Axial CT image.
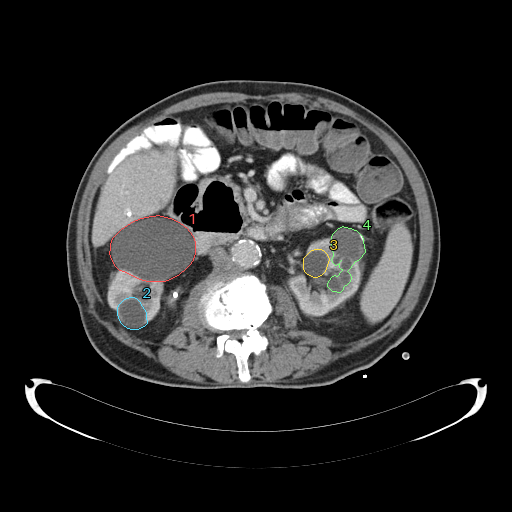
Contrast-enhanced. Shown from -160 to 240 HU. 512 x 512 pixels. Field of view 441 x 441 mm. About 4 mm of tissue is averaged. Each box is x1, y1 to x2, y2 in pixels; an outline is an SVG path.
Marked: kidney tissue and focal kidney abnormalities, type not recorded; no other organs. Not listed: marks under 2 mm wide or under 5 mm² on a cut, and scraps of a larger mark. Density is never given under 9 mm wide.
Right kidney tissue: outline M119 269L125 270L143 279L162 280V293L159 300L158 313L147 322L145 320V313L136 299L137 298L144 300L150 296V288L145 283L138 286L135 289L132 295L134 299L127 300L120 306L119 314L108 304V287H110L115 282L117 277L116 270Z. Left kidney tissue: in two parts, outline M360 258L362 264V281L358 292L342 302L335 310L326 315L311 316L306 314V312L302 311L299 308L296 298L289 293L285 287L287 280L294 276L302 275L305 277L311 291L315 290L319 293L329 289L331 291H340L343 285L346 284L350 279V277L346 271L353 263V261Z and outline M331 236H333V247L335 252V257L333 260L336 264L338 263L340 259L343 260L341 263V267L344 270L339 278H336L334 274L332 277L327 276L325 274L326 272L324 271L328 259L323 252L315 251L312 252L308 256L306 255L308 247L312 240L322 238H329Z, cut through its middle third.
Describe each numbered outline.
1. Abnormality of the right kidney, 72 mm, about 15 HU inside, close to water in density, hypodense to the adjacent parenchyma (105 HU).
2. 27 mm abnormality of the right kidney, posterior part, about 5 HU inside, close to water in density, hypodense to the adjacent parenchyma (85 HU).
3. Abnormality of the left kidney, anterior part, 22 mm, mean about 5 HU, close to water in density.
4. The left kidney has an abnormality of 54 mm, anterolateral part, average density 15 HU, close to water in density, lower than the kidney tissue beside it (about 80 HU).
Marked but not outlined on the picture:
14 mm abnormality of the right kidney, at x1=107 y1=270 x2=118 y2=288.